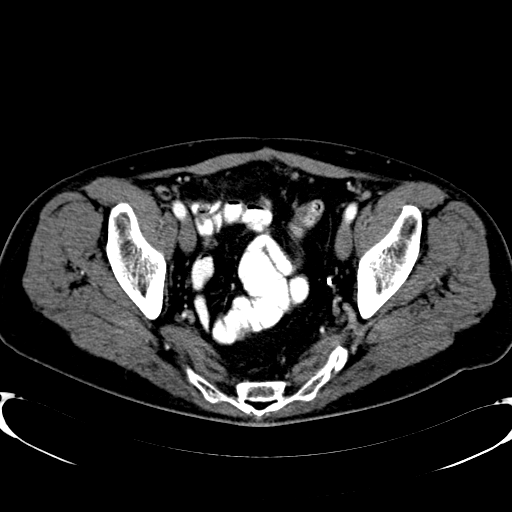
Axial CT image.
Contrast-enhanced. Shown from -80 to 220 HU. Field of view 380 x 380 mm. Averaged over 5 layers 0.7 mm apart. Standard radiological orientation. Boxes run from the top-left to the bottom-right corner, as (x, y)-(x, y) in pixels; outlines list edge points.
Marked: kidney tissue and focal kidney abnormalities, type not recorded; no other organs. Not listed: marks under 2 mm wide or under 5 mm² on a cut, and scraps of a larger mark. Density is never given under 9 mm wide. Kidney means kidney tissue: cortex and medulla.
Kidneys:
The slice lies below the level of the kidneys, by about 15 cm; no kidney tissue is cut.